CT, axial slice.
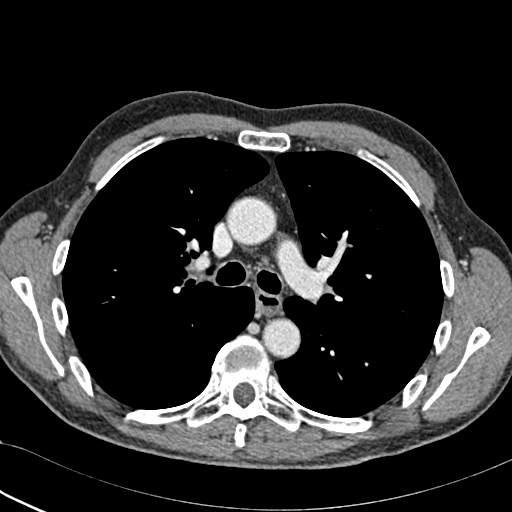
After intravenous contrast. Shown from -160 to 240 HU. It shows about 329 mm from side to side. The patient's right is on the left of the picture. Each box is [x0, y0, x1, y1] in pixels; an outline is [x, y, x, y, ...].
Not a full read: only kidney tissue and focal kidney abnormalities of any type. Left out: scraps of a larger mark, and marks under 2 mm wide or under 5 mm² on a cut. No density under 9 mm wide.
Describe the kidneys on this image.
The slice lies above the level of the kidney, by roughly 17 cm; no kidney tissue is cut.